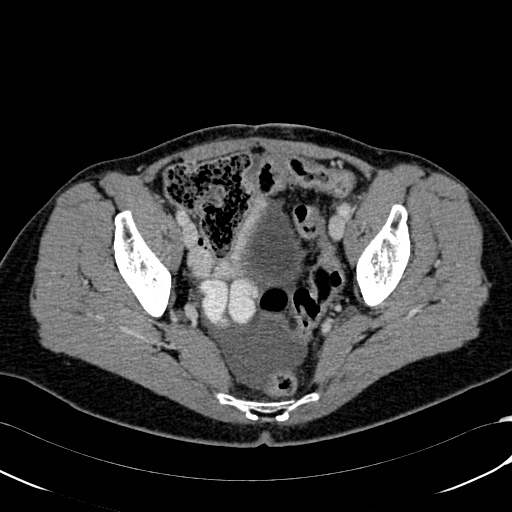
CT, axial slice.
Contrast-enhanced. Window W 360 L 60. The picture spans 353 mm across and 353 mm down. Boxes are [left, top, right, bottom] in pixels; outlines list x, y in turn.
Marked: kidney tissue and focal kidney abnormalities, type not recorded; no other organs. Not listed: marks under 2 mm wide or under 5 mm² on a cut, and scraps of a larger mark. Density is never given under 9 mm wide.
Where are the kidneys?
This slice is about 12 cm below the level of the kidneys and shows no kidney.
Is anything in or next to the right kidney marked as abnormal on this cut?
No.
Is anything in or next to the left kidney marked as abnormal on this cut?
No.